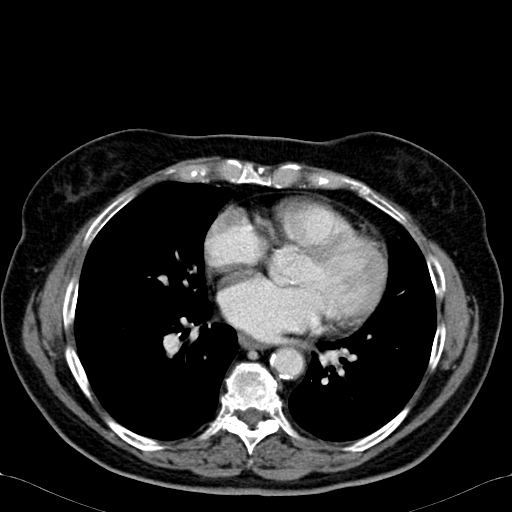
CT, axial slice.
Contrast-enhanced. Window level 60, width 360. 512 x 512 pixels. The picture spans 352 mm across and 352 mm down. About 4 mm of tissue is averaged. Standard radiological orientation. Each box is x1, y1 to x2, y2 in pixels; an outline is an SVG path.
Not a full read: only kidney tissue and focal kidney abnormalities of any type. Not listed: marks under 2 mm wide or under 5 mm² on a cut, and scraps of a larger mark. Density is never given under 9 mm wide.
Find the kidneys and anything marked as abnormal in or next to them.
No kidney is on this slice, which lies roughly 11 cm above the level of the kidney.